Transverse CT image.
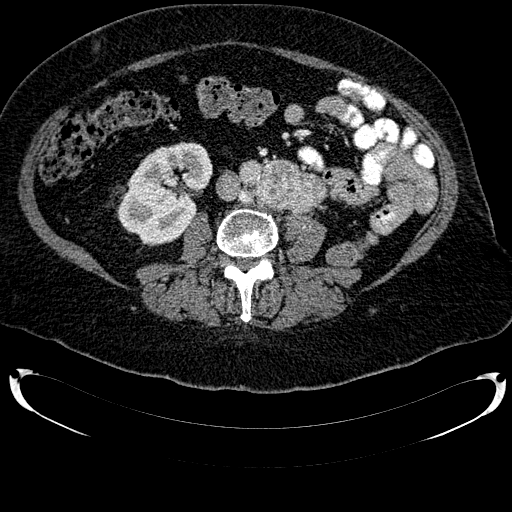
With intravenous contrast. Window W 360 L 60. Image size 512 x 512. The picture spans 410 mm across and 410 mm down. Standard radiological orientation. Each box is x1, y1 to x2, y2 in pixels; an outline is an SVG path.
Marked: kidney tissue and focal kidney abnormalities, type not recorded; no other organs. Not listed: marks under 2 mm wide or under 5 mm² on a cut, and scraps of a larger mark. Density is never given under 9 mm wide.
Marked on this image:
Right kidney tissue: outline M175 144H199V146H202L201 147L207 153L208 158L211 161L210 178L204 185L205 187H191L192 185L186 179L188 175V172L185 169L181 168L171 175V184L168 176L164 179L161 186L162 190L165 193L167 189V192L168 193L170 191V195L175 197L183 195L193 202L196 212L190 222L179 234L172 239L157 244H146L138 232L126 231V229L123 226V221L121 220L122 218L120 215V210L125 200V195L130 187V182L134 172L141 167L142 163L143 164L149 157L150 158L152 156L151 155H153L157 150L168 148L170 146H175Z. The left renal fossa holds no kidney.
The right kidney shows no marked lesion here.